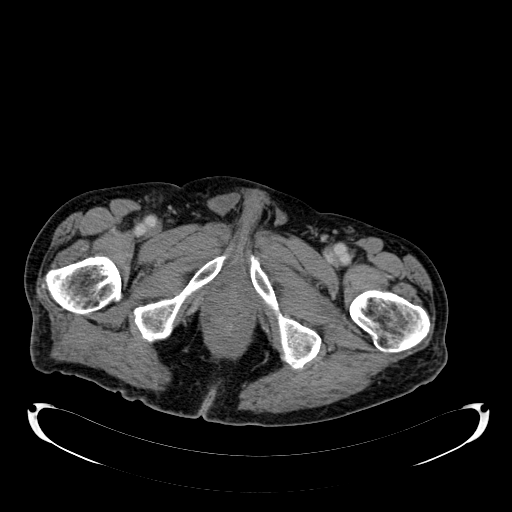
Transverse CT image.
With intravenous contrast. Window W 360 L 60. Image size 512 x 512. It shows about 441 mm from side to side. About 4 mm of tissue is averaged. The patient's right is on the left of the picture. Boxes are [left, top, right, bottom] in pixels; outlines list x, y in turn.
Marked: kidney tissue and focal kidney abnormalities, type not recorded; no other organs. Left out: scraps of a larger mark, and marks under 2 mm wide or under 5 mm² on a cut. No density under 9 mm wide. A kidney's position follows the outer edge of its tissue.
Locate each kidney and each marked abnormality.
This slice is roughly 18 cm below the level of the kidneys and shows no kidney.